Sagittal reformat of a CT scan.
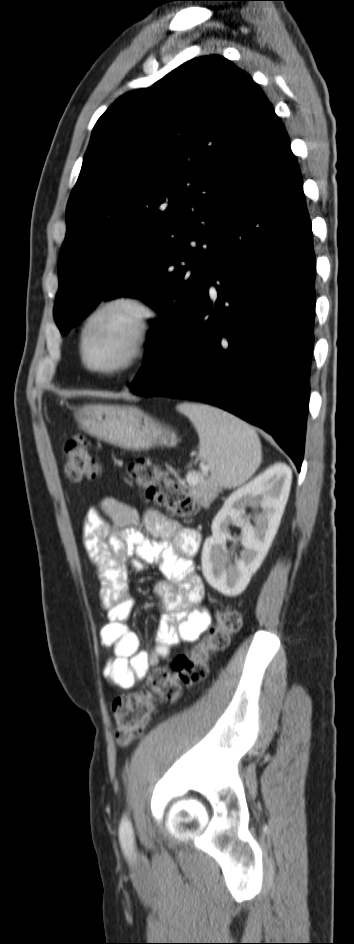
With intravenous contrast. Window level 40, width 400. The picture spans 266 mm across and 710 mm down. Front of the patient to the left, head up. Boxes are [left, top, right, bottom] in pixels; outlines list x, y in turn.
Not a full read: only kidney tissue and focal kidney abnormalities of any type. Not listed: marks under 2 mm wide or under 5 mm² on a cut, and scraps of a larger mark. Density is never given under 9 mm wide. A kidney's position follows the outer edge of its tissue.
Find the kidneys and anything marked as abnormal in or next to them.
Left kidney [199, 460, 294, 598].
No lesion is recorded in the left kidney on this cut.